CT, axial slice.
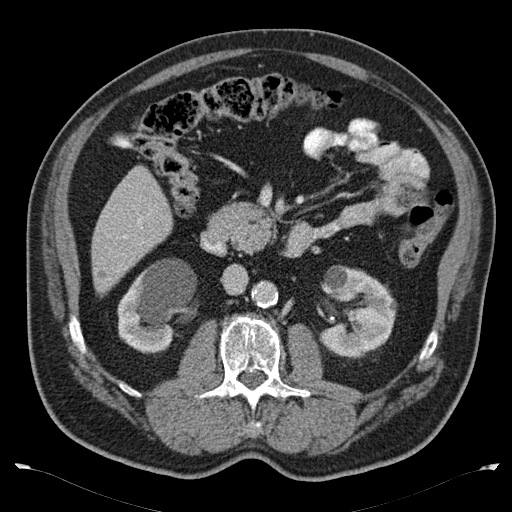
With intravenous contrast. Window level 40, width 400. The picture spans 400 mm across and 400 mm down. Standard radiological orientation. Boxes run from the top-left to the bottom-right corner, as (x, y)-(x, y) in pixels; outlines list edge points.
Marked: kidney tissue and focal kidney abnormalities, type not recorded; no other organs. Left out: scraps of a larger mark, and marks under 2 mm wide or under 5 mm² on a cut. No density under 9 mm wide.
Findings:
Right kidney tissue: outline (143, 271) (145, 272) (143, 277) (142, 290) (139, 295) (139, 299) (136, 306) (136, 312) (141, 319) (139, 324) (144, 329) (152, 331) (155, 330) (156, 327) (166, 327) (170, 331) (171, 337) (169, 345) (160, 352) (143, 352) (133, 347) (120, 335) (118, 335) (119, 302) (121, 302) (121, 300) (123, 299) (134, 281). Left kidney tissue: outline (344, 267) (360, 271) (375, 279) (381, 284) (387, 290) (393, 301) (390, 304) (389, 307) (393, 310) (396, 310) (395, 323) (393, 326) (392, 333) (388, 340) (380, 347) (373, 350) (366, 352) (362, 350) (360, 352) (360, 356) (339, 355) (330, 350) (325, 345) (321, 336) (325, 330) (333, 328) (338, 325) (343, 325) (349, 333) (351, 332) (356, 327) (356, 318) (361, 315) (361, 311) (366, 306) (365, 297) (362, 294) (358, 293) (352, 295) (348, 291) (338, 291) (347, 281) (348, 275), at the level of its interpolar region.
- Focal abnormality of the right kidney, at (133, 285)-(139, 290); seen only at its margin on this cut.
- Focal abnormality of the right kidney, anteromedial part, 57 by 42 mm, outline (170, 258) (183, 260) (190, 266) (192, 271) (197, 276) (196, 290) (193, 297) (185, 307) (176, 309) (173, 312) (171, 312) (169, 314) (168, 320) (164, 324) (153, 326) (141, 320) (136, 313) (136, 305) (139, 298) (139, 294) (142, 289) (143, 276) (147, 269) (157, 261); mean about 10 HU, close to water in density.
- The left kidney has a focal abnormality of 20 by 18 mm, anteromedial part, at (324, 266)-(349, 291); average density 10 HU, near water density.
- Focal abnormality of the left kidney, at (359, 349)-(366, 357); smaller than 5 mm in this plane.
- Focal abnormality of the left kidney, at (374, 295)-(387, 307); seen only at its margin on this cut.
- 8 by 7 mm focal abnormality of the left kidney, at (388, 300)-(400, 311).